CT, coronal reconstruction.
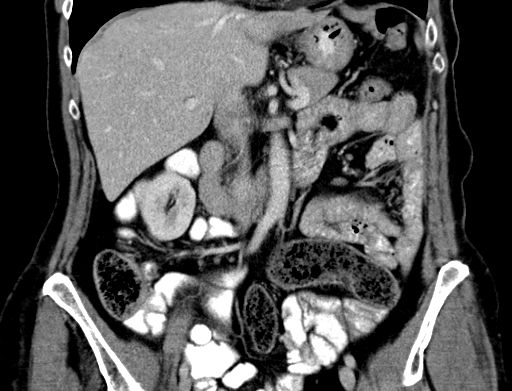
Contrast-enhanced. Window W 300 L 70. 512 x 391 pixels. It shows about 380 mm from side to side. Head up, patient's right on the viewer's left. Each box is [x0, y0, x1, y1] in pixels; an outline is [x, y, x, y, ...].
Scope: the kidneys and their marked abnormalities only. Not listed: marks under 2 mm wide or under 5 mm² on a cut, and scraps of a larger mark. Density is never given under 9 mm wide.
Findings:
Right kidney [139, 171, 197, 243]. The left kidney is not seen on this cut.
No focal abnormality is recorded in the right kidney on this cut.